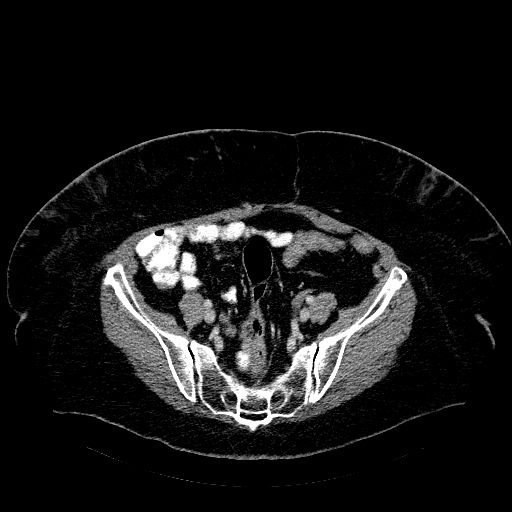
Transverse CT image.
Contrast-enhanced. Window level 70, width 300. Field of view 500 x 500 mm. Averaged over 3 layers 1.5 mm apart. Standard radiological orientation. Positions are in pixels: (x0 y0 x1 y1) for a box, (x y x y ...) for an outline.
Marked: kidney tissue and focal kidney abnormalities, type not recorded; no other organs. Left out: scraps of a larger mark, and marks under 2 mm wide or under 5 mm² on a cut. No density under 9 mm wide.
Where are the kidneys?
The slice lies below the level of the kidneys, by about 12 cm; no kidney tissue is cut.
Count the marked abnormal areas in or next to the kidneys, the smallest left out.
None.